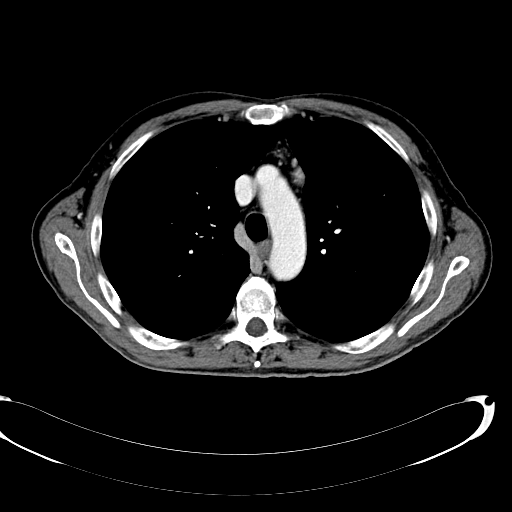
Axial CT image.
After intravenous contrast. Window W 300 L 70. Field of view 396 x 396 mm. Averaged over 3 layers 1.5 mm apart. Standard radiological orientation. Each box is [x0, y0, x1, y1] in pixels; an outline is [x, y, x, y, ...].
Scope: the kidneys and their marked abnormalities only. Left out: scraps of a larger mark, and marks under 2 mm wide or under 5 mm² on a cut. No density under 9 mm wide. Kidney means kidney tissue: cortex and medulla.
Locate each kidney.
No kidney is on this slice, which lies roughly 18 cm above the level of the kidney.
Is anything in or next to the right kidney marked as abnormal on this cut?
No.
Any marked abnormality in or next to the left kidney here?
No.